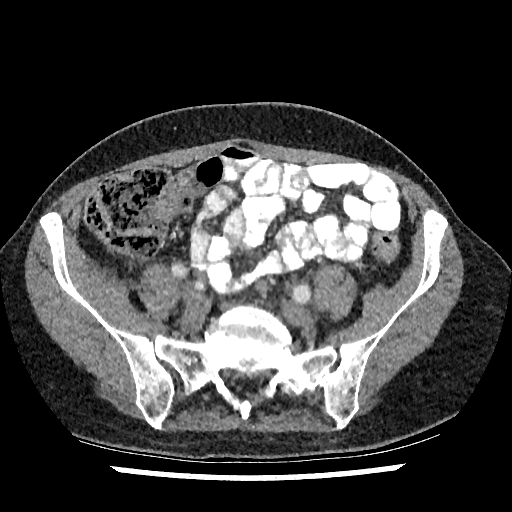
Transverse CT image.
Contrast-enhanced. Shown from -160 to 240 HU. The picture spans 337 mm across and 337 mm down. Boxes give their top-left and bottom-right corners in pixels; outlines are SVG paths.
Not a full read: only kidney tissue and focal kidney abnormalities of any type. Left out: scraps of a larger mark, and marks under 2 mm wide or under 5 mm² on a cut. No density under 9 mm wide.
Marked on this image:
This slice is about 7 cm below the level of the kidneys and shows no kidney.